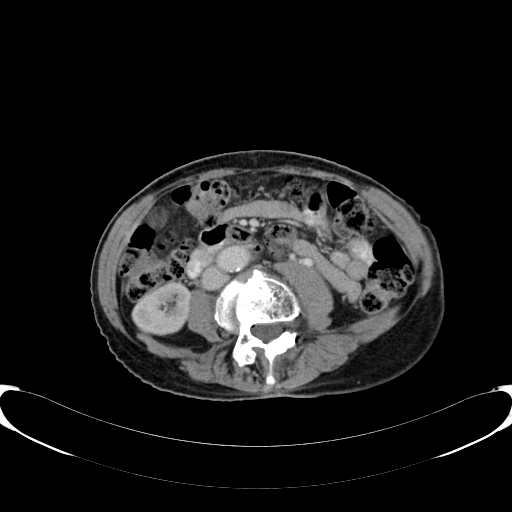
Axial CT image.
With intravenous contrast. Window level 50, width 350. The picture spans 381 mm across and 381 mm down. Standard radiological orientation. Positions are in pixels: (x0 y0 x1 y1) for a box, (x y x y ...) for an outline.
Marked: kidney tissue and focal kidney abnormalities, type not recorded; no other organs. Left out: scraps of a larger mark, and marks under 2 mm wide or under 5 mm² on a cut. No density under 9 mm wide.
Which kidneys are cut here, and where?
Right kidney tissue: outline (169 283 183 284 187 287 190 292 190 311 186 324 179 331 167 335 155 335 140 330 132 320 132 311 134 307 149 292 156 290), at the level of its lower pole. This cut lies at the very end of the left kidney.
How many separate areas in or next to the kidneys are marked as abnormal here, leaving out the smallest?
One.
- Right renal abnormality, at (173 293 179 300); only its edge is cut here.